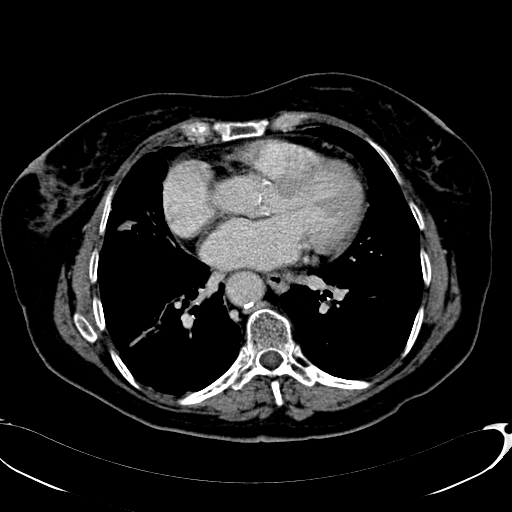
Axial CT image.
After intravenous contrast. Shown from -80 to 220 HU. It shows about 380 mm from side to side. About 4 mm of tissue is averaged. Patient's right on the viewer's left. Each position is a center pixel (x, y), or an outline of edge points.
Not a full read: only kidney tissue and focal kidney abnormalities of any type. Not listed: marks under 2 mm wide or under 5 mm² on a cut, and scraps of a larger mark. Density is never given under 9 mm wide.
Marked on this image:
The slice lies above the level of the kidneys, by roughly 11 cm; no kidney tissue is cut.